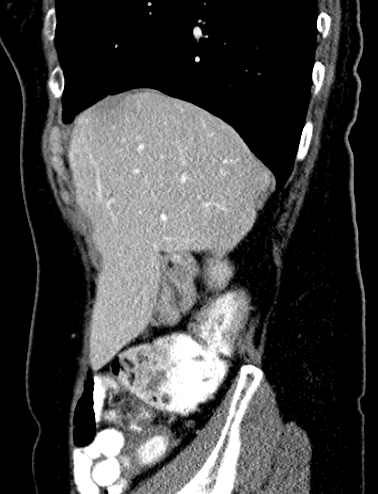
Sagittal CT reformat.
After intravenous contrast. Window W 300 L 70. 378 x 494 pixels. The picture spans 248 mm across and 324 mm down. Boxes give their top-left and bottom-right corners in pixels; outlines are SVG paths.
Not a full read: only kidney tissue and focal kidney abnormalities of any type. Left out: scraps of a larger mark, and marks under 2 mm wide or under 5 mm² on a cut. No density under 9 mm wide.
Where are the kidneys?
Right kidney tissue: x1=203 y1=255 x2=235 y2=289.
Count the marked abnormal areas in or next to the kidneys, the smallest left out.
None.
The right kidney shows no marked abnormality here.